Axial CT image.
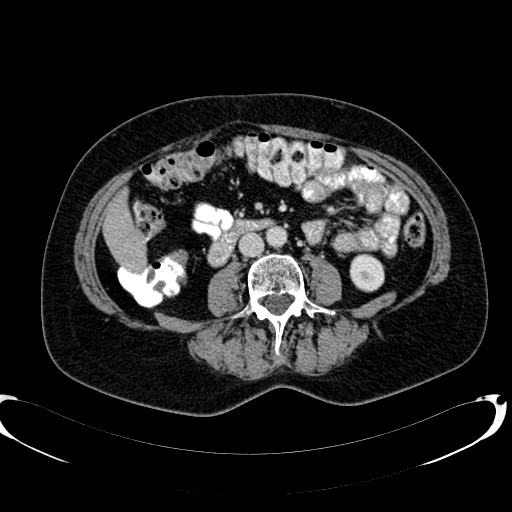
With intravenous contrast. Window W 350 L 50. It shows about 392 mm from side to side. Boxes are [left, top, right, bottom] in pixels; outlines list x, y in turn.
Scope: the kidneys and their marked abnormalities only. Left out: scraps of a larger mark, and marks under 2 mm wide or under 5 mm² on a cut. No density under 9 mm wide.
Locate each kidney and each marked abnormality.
The right kidney is not seen on this cut. Left kidney [348, 253, 387, 293], cut through its lower third.
No abnormality is recorded in the left kidney on this cut.